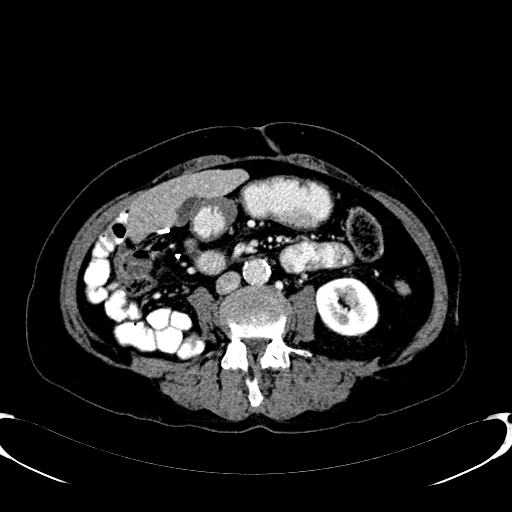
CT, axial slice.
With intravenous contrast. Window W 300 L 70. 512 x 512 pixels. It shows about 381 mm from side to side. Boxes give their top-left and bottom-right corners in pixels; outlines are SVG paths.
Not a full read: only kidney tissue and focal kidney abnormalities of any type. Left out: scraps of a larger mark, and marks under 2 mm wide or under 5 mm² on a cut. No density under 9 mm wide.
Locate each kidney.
The right kidney is not seen on this cut. Left kidney tissue: outline M341 278H355L362 284L366 285L372 295L374 296L376 305L378 306V321L370 331L362 333L361 335L347 336L341 335L340 333L333 331L325 324L323 318L321 317L320 311L318 310V289L321 286L327 284L328 282Z; the slice crosses its lower pole.
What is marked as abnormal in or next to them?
The left kidney shows no marked focal lesion here.